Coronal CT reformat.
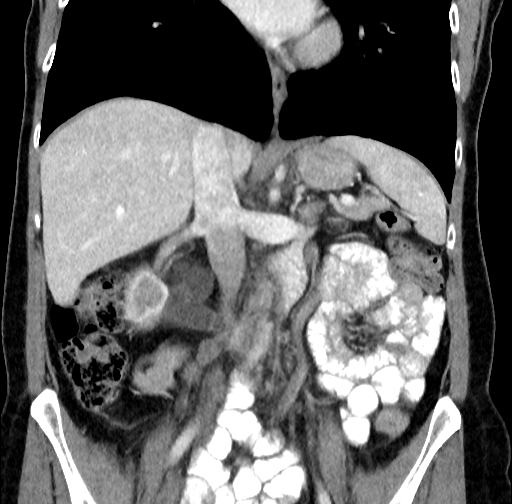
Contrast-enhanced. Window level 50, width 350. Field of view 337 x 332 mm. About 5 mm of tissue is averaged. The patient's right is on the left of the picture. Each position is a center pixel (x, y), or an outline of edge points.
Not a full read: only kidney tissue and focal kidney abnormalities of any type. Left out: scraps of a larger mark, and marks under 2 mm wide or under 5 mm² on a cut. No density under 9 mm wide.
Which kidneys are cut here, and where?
Right kidney tissue: outline (138, 269) (150, 270) (163, 281) (169, 291) (168, 300) (161, 318) (150, 327) (139, 327) (135, 325) (127, 316) (126, 290) (128, 288) (131, 277) (134, 272). No left kidney on this image.
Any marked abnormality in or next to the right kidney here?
No. The right kidney shows no marked focal lesion here.
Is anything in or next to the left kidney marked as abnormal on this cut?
No.